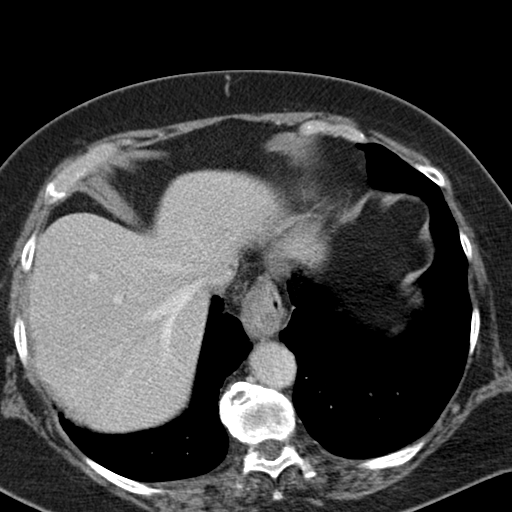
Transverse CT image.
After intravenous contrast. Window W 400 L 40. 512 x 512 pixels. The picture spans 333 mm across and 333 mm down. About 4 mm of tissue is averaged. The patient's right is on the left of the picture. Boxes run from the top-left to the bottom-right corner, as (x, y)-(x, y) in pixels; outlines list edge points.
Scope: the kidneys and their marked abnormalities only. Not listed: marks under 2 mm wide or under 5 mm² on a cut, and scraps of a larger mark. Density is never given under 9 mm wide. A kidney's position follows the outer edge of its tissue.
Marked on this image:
The slice lies above the level of the kidneys, by roughly 5 cm; no kidney tissue is cut.